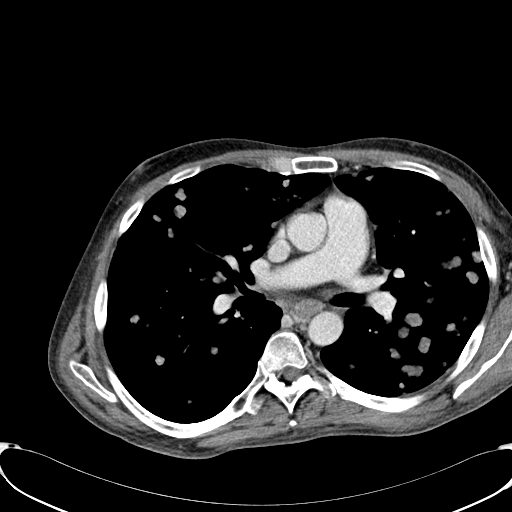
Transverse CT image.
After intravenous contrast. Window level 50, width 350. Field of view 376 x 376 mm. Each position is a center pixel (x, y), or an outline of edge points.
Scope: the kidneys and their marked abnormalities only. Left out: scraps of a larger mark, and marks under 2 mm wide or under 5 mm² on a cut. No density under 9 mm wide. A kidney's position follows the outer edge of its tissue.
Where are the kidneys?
No kidney is on this slice, which lies about 15 cm above the level of the kidneys.
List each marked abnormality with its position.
None.